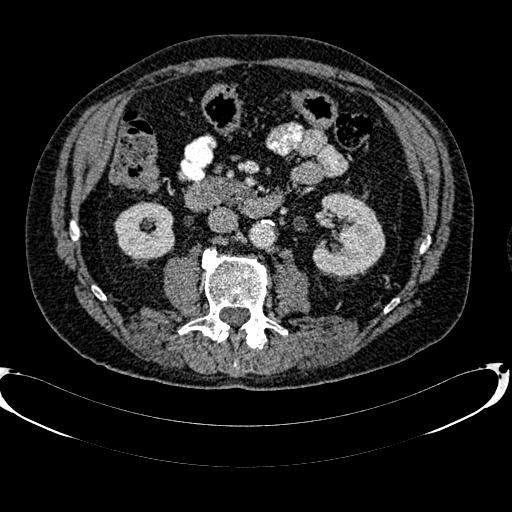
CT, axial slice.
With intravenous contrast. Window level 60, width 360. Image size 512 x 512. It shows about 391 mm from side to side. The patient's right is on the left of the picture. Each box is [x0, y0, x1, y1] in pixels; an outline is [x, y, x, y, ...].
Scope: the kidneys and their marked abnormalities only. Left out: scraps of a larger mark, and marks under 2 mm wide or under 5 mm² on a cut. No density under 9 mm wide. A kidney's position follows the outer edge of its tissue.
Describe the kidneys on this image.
The right renal parenchyma is at [113, 200, 177, 261]; the slice crosses its lower pole. Left kidney tissue: [311, 192, 387, 278]; the slice crosses its interpolar region.
No focal abnormality is recorded in either kidney on this cut.